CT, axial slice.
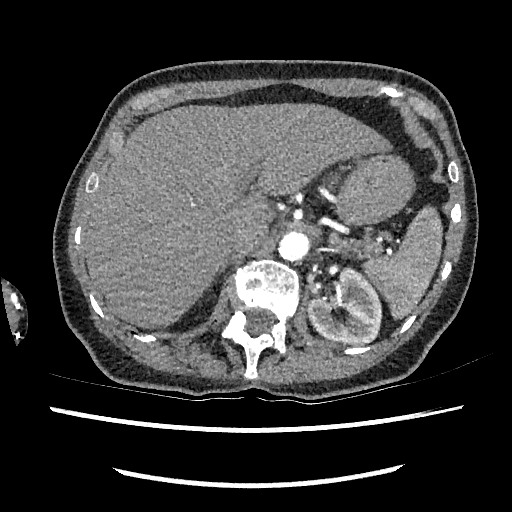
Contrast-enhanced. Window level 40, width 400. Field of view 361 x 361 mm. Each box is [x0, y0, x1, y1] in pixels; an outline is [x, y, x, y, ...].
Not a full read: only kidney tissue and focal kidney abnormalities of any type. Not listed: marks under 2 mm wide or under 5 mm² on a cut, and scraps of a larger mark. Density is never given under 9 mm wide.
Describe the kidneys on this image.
This cut lies at the very end of the right kidney. Left kidney [306, 266, 384, 347], at the level of its mid portion.
No lesion is recorded in the left kidney on this cut.